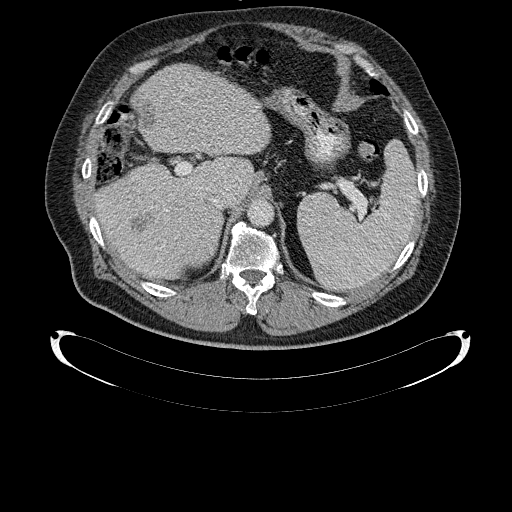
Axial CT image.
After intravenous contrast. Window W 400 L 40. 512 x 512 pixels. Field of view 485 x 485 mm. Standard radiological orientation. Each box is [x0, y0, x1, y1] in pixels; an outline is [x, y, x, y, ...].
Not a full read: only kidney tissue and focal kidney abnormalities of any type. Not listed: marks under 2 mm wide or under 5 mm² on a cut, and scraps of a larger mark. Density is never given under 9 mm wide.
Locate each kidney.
This slice is less than 3 cm above the level of the kidneys and shows no kidney.
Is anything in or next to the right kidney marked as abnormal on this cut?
No.
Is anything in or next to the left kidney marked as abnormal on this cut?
No.